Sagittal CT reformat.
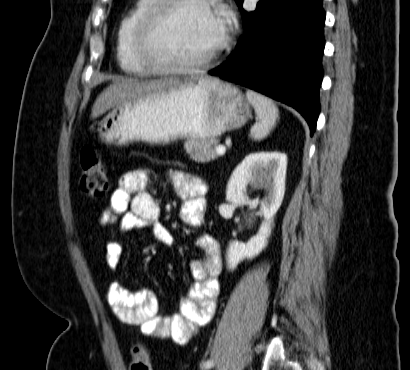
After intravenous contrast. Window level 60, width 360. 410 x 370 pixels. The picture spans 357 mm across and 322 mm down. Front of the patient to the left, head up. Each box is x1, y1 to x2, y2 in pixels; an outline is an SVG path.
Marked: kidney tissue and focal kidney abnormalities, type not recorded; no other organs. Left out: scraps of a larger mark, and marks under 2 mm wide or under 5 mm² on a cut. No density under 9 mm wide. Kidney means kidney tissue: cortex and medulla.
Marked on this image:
Left kidney tissue: outline M275 150L285 153L287 156L285 192L280 207L272 220L270 234L267 237L266 245L263 250L251 258L243 259L235 267L231 268L228 266L227 263L228 247L234 240L242 243H246L259 231L264 221V218L259 212V208L266 194L262 188H250L248 190L249 201L247 203H239L236 205H231L226 198L228 181L232 176L235 168L250 153Z.
Marked area at the sinus of the left kidney, at x1=241 y1=216 x2=257 y2=229; seen only at its margin on this cut; lesion or part of the collecting system, not told apart. Focal lesion of the left kidney, posterior upper pole, 17 mm, at x1=265 y1=157 x2=280 y2=178; attenuation near 65 HU, darker than the nearby kidney tissue (about 130 HU).
Impression: two marked areas on this image.